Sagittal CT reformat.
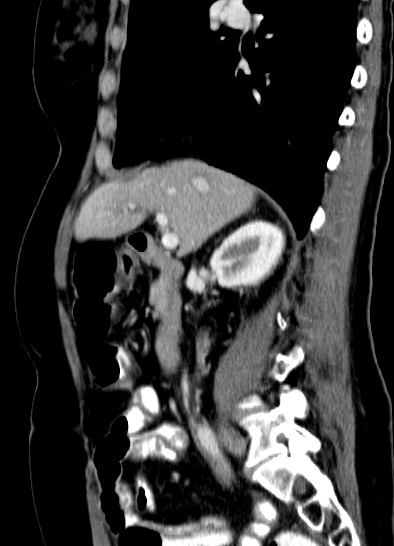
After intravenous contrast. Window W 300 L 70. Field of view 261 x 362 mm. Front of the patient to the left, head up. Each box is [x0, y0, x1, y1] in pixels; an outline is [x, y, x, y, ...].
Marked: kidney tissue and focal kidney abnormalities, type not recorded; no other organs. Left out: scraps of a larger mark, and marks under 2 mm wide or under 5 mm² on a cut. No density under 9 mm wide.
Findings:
The right renal parenchyma is at [209, 218, 287, 291].